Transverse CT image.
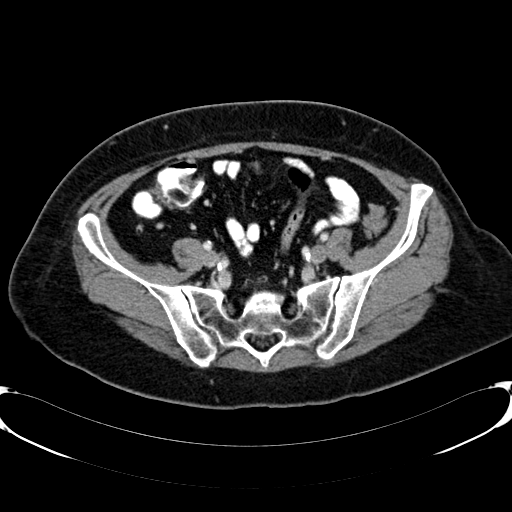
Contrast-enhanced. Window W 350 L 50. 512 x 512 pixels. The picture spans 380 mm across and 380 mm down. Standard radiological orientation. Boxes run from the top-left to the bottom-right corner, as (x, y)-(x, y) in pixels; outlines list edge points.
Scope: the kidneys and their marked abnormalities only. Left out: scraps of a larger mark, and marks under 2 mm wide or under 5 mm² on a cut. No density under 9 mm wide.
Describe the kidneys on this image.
The slice lies below the level of the kidney, by about 6 cm; no kidney tissue is cut.